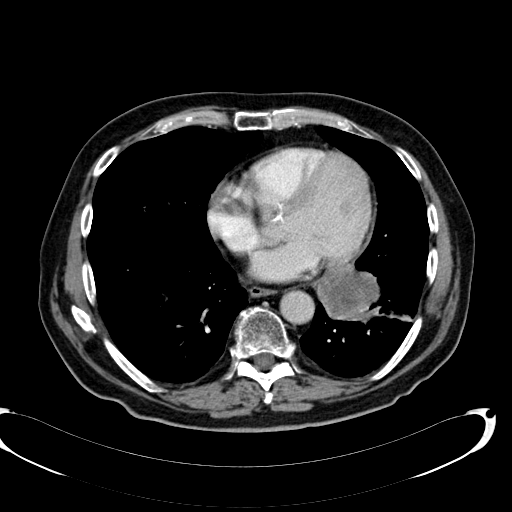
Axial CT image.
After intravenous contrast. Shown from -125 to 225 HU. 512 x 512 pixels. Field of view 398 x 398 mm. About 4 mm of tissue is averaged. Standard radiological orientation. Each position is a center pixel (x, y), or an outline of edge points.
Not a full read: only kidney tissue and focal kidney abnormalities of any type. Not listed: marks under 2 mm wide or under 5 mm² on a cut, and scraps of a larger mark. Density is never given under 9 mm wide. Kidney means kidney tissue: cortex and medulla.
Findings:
This slice is roughly 10 cm above the level of the kidneys and shows no kidney.